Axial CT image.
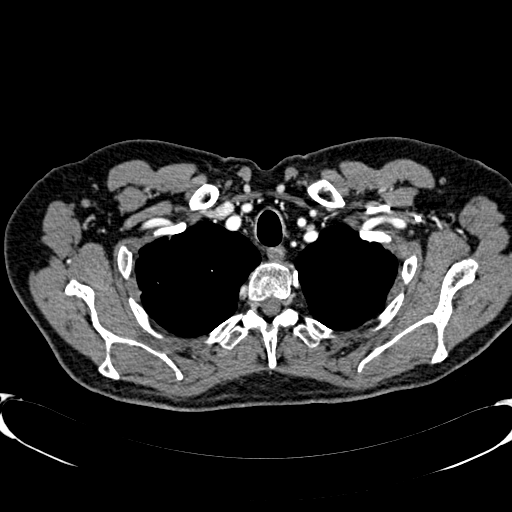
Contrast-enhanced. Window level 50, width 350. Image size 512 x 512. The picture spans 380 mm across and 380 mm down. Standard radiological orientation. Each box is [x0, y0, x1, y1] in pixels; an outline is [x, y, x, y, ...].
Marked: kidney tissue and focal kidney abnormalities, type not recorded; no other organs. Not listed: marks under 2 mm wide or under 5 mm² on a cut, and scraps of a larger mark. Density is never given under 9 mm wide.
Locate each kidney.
No kidney is on this slice, which lies roughly 28 cm above the level of the kidneys.
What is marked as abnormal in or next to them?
None.